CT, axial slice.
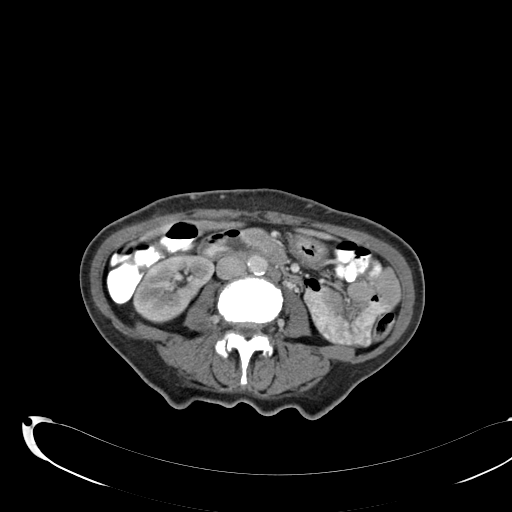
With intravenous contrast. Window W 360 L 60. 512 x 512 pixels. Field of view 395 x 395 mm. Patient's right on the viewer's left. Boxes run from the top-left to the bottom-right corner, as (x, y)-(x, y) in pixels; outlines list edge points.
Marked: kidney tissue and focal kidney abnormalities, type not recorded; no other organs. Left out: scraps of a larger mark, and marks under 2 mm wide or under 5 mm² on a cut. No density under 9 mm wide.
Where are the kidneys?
The right renal parenchyma is at (133, 254)-(216, 323). The left kidney is not seen on this cut.
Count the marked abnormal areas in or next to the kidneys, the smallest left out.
None.
No focal lesion is recorded in the right kidney on this cut.